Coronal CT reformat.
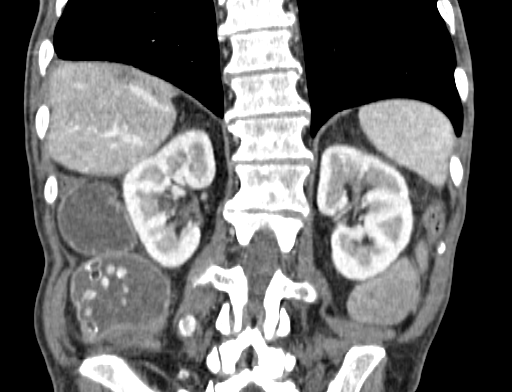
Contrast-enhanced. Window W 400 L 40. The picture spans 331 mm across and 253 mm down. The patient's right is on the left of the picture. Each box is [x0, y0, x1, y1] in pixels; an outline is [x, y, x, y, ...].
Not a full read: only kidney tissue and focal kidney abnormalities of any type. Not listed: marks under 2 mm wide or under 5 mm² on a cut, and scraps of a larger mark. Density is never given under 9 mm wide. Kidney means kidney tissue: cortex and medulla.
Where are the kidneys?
The right renal parenchyma is at [123, 128, 217, 269]. Left kidney [315, 143, 415, 283].
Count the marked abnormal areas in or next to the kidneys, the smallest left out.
None.
No focal lesion is recorded in either kidney on this cut.